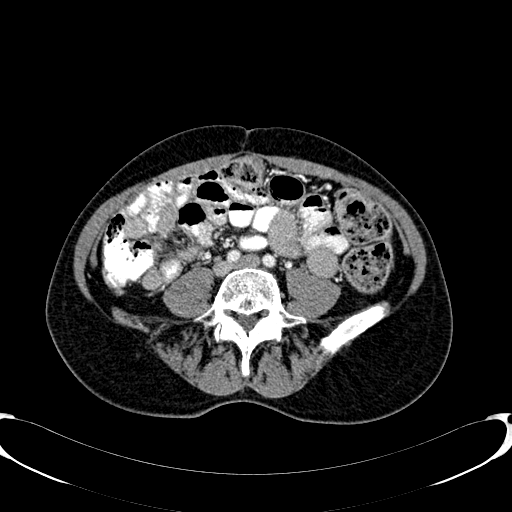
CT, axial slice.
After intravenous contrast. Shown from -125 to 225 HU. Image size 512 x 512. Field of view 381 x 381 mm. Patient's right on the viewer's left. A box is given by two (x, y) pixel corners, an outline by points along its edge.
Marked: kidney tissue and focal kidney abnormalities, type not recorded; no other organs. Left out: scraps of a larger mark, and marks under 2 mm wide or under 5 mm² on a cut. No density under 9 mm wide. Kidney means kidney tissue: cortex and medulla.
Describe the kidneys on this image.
The slice lies below the level of the kidneys, by about 4 cm; no kidney tissue is cut.